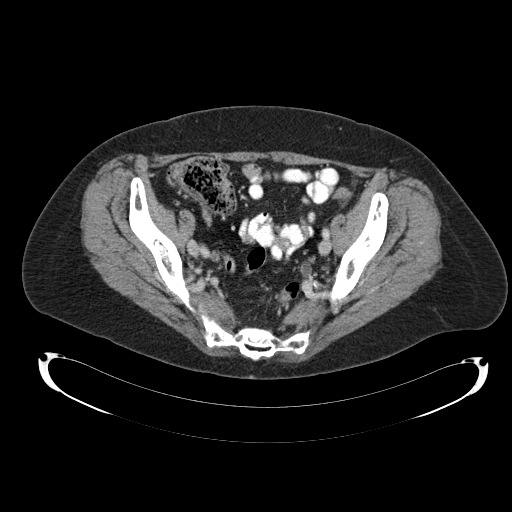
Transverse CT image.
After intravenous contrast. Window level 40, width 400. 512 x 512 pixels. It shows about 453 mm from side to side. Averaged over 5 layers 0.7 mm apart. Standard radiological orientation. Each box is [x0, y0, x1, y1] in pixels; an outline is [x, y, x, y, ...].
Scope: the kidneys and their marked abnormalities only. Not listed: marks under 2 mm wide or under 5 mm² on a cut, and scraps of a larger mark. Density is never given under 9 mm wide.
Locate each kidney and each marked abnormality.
No kidney is on this slice, which lies roughly 9 cm below the level of the kidneys.